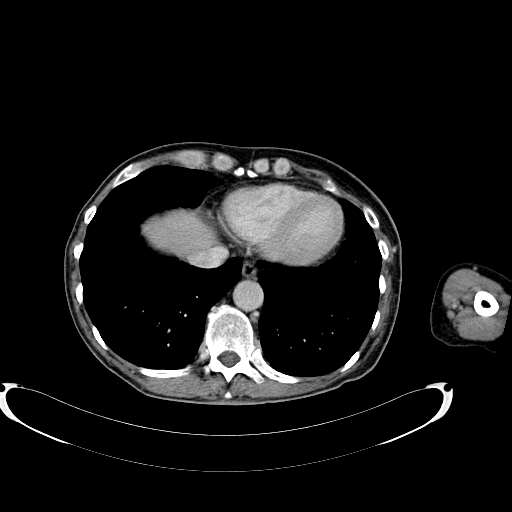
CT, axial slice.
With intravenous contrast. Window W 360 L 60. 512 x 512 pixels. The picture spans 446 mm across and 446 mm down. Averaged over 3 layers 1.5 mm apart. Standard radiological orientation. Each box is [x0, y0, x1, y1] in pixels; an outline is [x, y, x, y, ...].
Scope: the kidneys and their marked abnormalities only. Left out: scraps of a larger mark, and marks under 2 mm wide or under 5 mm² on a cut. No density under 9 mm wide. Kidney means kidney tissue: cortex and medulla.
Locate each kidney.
The slice lies above the level of the kidneys, by about 5 cm; no kidney tissue is cut.
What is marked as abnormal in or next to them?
None.